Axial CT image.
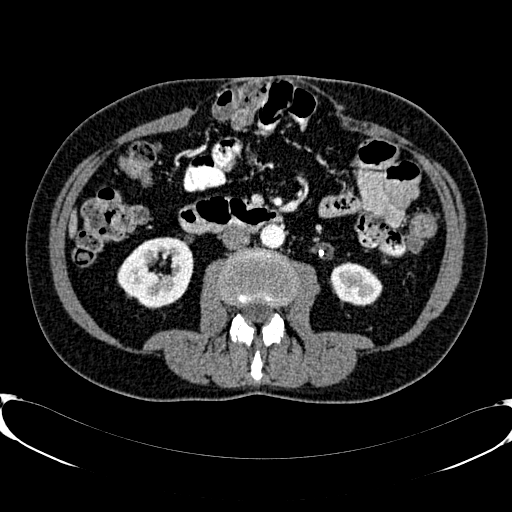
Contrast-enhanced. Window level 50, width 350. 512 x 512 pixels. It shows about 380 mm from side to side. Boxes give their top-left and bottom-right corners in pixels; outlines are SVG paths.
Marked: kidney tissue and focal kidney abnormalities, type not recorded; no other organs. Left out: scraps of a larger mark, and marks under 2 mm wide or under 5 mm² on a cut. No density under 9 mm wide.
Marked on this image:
Right kidney tissue: outline M155 238H175L176 240L185 243L192 253L194 270L192 272V277H190V282L187 285L185 292L175 302L160 307H148L143 305L138 298L129 295L124 290V288L118 282V274L121 265L124 263V261L140 245Z. Left kidney tissue: outline M344 263L361 265L362 267L371 271L380 280L381 292L379 298L375 302L370 303L369 305H356L355 303L346 302L345 300H342L337 295V293L334 291L333 284L331 283V274L333 273L335 267H339Z, cut through its lower pole.
No lesion is recorded in either kidney on this cut.